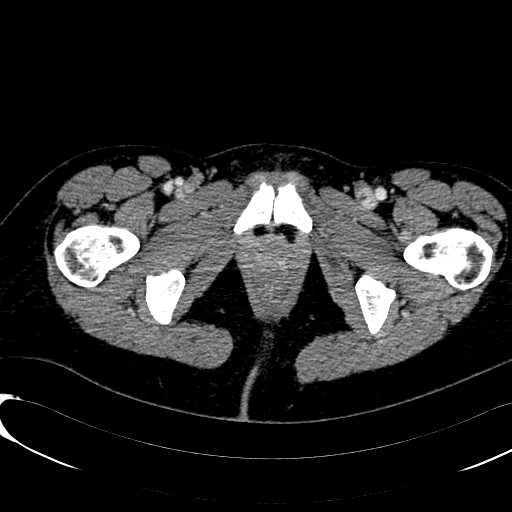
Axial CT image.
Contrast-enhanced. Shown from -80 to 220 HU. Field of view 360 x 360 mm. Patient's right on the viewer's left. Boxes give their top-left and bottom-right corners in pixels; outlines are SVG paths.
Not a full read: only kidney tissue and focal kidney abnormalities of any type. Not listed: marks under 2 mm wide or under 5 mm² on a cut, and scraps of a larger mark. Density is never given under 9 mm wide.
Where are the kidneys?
The slice lies below the level of the kidneys, by about 19 cm; no kidney tissue is cut.
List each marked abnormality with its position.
None.